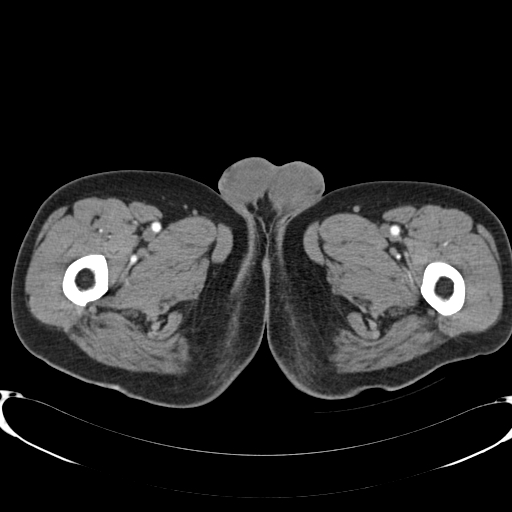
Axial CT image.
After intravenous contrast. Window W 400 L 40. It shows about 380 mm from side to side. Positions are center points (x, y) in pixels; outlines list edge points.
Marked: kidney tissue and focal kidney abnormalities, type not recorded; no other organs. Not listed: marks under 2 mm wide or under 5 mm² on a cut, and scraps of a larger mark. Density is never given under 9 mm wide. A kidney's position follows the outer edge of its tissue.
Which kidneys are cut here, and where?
The slice lies below the level of the kidneys, by roughly 29 cm; no kidney tissue is cut.
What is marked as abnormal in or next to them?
None.